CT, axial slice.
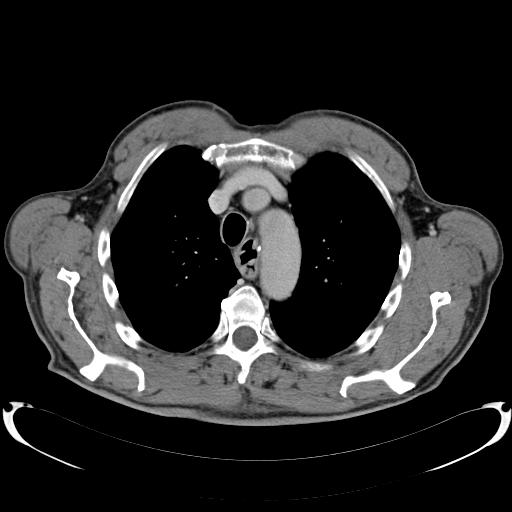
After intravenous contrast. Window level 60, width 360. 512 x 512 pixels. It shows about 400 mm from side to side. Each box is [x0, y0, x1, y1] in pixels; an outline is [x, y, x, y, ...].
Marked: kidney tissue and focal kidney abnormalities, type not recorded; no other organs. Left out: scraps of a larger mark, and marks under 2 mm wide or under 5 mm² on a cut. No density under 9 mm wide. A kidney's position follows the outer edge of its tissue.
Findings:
The slice lies above the level of the kidneys, by about 15 cm; no kidney tissue is cut.